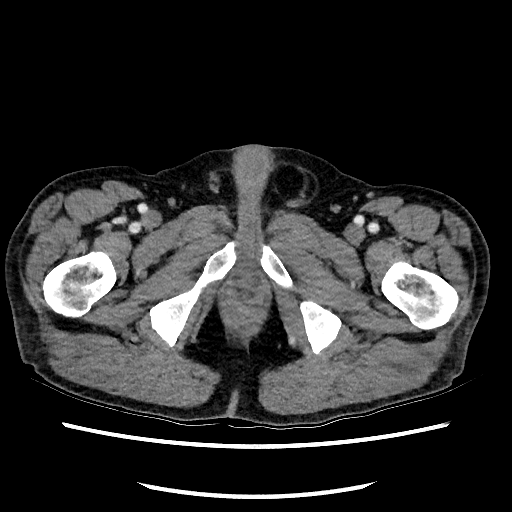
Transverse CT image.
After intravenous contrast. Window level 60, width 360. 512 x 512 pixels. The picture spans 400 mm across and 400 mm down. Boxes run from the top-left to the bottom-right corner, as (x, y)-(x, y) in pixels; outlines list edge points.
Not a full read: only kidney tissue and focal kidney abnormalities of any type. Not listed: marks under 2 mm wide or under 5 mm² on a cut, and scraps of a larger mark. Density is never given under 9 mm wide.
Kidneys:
The slice lies below the level of the kidneys, by about 23 cm; no kidney tissue is cut.